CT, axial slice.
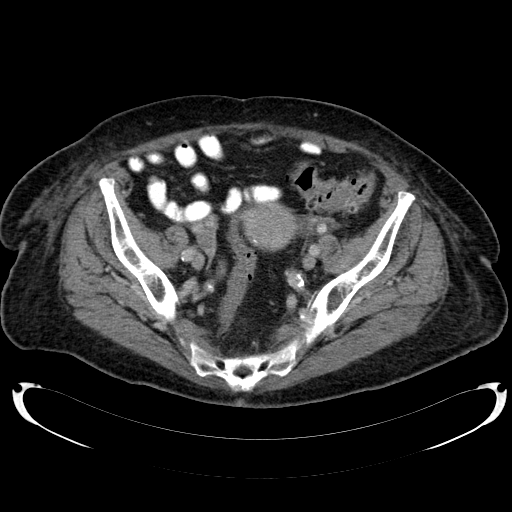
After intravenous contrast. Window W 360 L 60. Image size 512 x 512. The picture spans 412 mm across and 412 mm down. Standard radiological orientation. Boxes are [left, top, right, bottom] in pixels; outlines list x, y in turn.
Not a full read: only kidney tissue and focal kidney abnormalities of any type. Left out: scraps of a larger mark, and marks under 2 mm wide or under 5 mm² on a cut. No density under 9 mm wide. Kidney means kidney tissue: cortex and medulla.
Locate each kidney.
This slice is roughly 10 cm below the level of the kidneys and shows no kidney.
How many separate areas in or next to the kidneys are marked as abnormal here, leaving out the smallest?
None.